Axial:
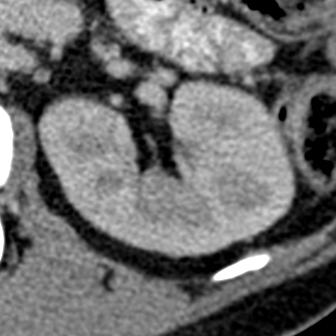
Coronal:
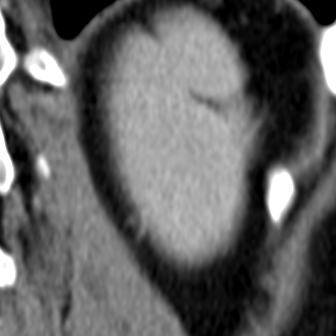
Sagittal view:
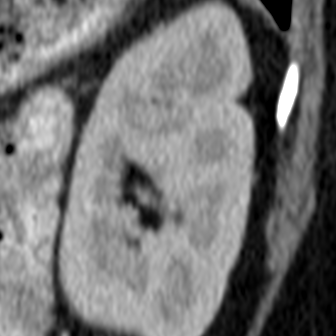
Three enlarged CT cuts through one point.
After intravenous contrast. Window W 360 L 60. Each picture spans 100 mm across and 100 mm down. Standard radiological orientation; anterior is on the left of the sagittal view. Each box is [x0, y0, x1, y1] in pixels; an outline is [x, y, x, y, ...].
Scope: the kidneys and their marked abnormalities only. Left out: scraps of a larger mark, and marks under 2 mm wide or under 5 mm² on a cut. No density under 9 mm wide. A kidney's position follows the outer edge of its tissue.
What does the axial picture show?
Left kidney tissue: [37, 77, 298, 261], cut through its middle third.
No focal abnormality is marked in the left kidney on this image.
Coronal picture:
Left kidney [105, 3, 257, 259].
No focal abnormality is marked in the left kidney on this image.
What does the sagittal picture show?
The left renal parenchyma is at [55, 0, 258, 335].
No focal lesion is recorded in the left kidney on this cut.